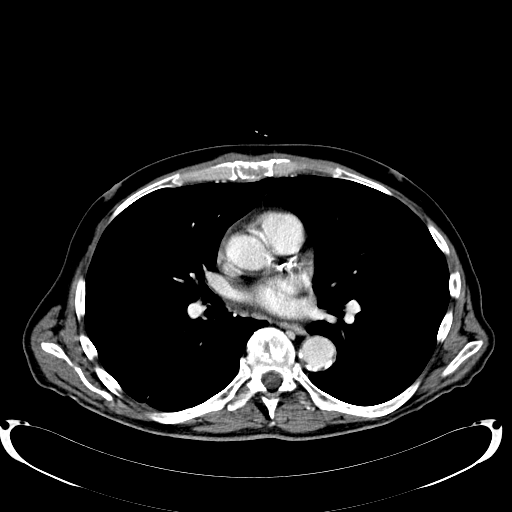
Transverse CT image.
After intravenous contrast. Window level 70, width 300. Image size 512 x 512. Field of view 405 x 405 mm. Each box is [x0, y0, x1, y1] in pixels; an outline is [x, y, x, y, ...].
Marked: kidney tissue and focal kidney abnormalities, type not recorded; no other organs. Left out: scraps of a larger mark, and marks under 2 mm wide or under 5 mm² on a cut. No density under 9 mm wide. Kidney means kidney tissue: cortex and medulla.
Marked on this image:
The slice lies above the level of the kidney, by about 15 cm; no kidney tissue is cut.